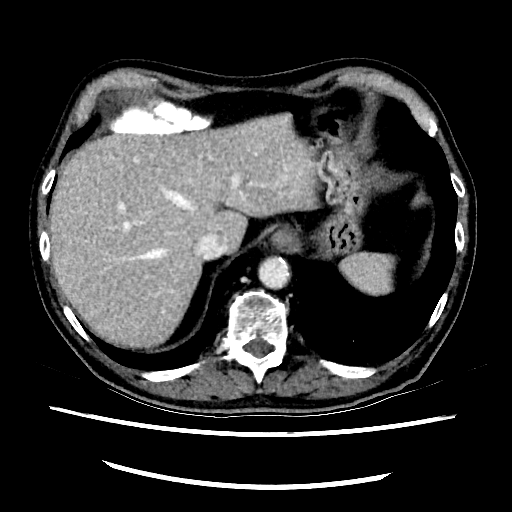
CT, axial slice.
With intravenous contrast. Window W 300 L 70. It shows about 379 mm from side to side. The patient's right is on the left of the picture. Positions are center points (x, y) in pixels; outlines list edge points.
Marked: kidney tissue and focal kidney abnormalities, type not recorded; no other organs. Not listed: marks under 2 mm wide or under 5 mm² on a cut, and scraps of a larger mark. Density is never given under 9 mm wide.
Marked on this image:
This slice is about 4 cm above the level of the kidneys and shows no kidney.